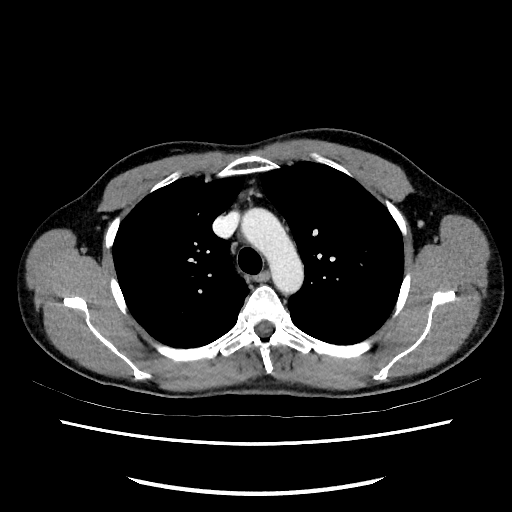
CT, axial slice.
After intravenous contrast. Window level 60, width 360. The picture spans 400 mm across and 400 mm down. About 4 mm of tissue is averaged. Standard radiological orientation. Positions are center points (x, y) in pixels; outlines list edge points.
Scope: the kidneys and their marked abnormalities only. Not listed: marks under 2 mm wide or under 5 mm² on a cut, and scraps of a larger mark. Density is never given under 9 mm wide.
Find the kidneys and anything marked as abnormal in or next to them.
This slice is about 21 cm above the level of the kidneys and shows no kidney.